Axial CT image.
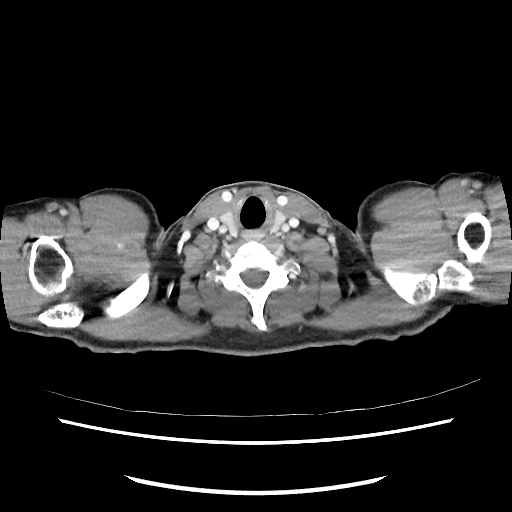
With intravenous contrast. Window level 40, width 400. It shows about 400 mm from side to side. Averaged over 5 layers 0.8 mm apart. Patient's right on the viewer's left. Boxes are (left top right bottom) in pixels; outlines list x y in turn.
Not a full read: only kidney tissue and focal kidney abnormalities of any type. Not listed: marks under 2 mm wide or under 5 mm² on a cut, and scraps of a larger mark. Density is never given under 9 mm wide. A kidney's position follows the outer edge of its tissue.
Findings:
This slice is about 31 cm above the level of the kidneys and shows no kidney.